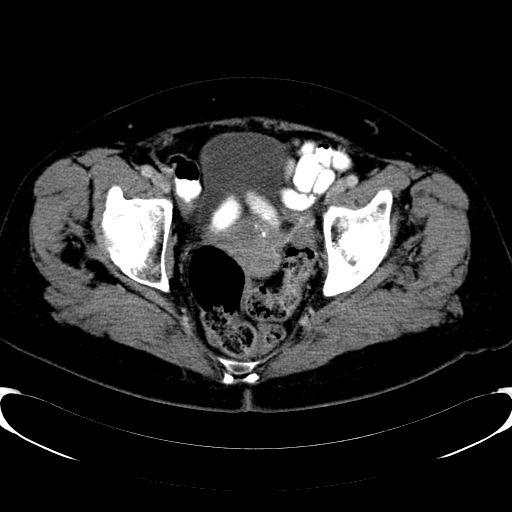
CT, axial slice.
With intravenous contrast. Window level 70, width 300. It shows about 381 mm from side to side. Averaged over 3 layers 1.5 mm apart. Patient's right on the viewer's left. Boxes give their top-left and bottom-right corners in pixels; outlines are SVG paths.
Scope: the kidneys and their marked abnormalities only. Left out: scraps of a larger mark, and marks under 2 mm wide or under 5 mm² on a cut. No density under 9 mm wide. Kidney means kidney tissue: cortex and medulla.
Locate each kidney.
This slice is roughly 11 cm below the level of the kidneys and shows no kidney.
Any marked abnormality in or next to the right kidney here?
No.
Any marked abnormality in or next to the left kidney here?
No.